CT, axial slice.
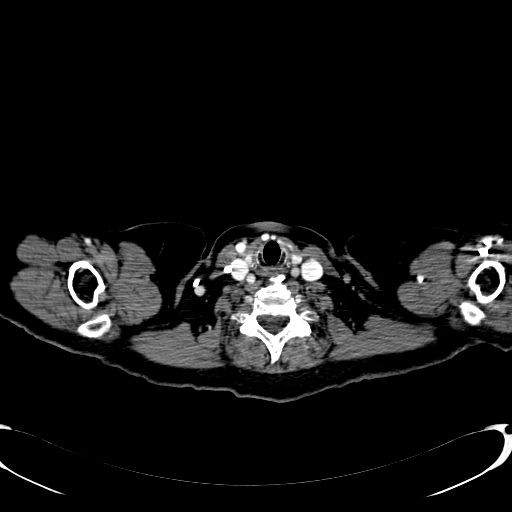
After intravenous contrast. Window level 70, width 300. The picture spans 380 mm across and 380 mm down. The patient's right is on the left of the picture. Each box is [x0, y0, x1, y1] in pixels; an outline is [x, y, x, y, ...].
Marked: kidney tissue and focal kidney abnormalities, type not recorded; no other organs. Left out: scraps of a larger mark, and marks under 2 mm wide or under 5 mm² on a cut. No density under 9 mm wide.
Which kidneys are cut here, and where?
This slice is about 28 cm above the level of the kidneys and shows no kidney.
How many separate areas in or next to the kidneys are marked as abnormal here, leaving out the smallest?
None.